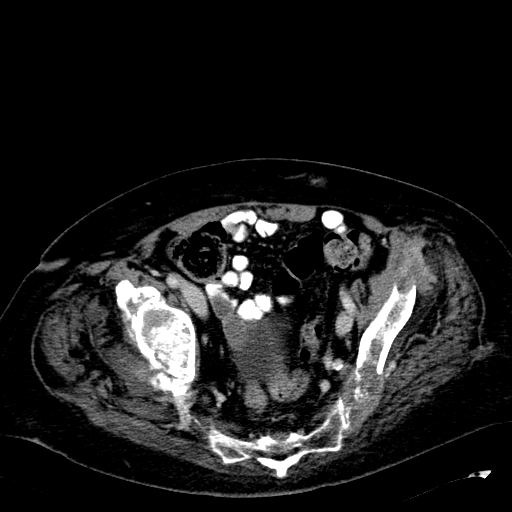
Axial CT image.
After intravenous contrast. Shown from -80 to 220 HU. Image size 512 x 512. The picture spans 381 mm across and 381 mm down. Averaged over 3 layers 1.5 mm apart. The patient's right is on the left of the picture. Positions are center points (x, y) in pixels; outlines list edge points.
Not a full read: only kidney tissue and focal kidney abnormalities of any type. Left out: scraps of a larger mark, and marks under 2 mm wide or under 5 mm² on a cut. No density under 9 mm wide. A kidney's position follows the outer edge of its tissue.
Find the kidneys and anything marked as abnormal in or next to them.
The slice lies below the level of the kidneys, by about 9 cm; no kidney tissue is cut.